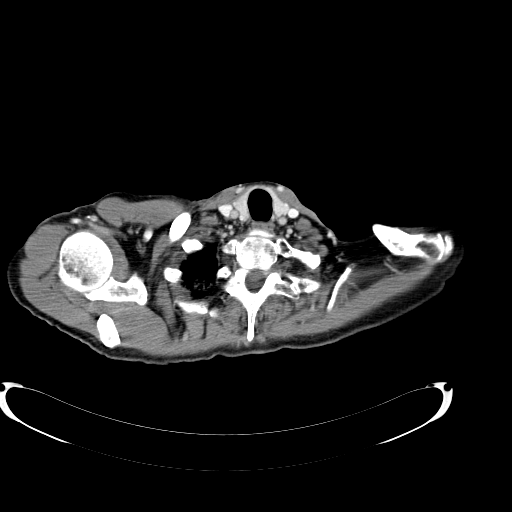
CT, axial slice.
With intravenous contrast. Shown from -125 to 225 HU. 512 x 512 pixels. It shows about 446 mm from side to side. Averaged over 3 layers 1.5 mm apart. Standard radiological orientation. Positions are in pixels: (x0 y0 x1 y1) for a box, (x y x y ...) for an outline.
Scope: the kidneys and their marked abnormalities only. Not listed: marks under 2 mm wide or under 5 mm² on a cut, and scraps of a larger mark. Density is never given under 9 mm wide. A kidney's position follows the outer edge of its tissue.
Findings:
No kidney is on this slice, which lies roughly 29 cm above the level of the kidneys.